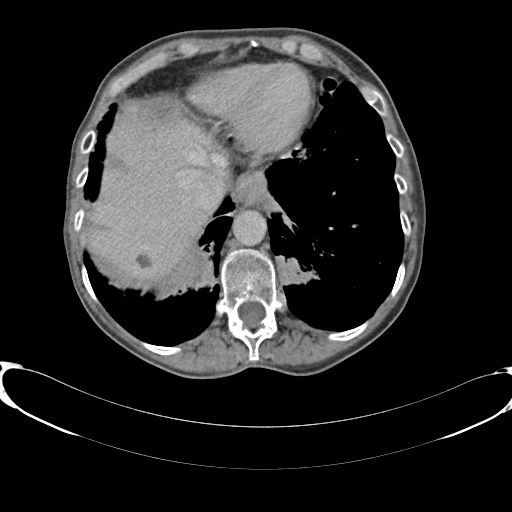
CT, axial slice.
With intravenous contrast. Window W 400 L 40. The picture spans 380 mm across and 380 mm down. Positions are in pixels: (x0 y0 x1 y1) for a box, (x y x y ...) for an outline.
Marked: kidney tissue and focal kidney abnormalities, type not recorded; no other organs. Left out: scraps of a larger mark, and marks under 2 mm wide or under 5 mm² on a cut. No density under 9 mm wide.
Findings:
This slice is less than 3 cm above the level of the kidneys and shows no kidney.